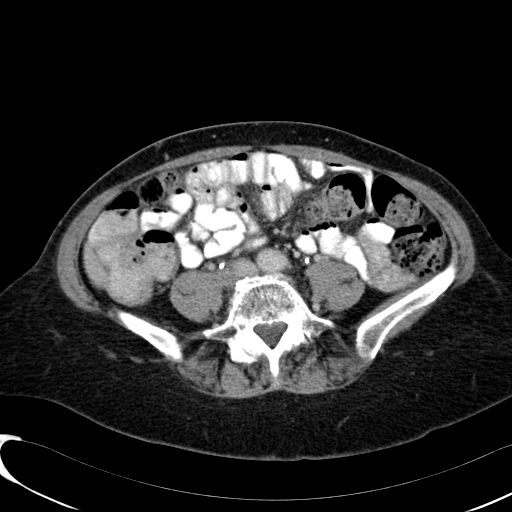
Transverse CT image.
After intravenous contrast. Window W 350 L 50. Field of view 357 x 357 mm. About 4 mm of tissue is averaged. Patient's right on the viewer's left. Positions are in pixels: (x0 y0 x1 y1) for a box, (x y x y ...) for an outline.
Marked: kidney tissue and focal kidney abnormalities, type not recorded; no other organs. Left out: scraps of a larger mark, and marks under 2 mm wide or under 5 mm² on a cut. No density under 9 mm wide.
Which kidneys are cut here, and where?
This slice is roughly 3 cm below the level of the kidneys and shows no kidney.
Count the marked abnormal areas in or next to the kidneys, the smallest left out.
None.